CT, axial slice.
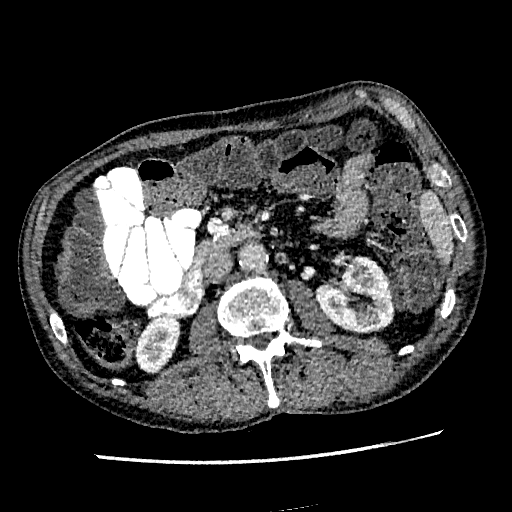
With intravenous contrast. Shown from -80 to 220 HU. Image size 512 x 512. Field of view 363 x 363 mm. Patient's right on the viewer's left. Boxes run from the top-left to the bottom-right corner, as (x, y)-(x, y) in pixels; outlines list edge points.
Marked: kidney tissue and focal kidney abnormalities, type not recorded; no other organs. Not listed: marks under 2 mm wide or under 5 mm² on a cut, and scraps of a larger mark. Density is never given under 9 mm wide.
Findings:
Right kidney (135, 315)-(183, 374), cut through its lower third. Left kidney (314, 256)-(396, 334).
No focal abnormality is marked in either kidney on this image.